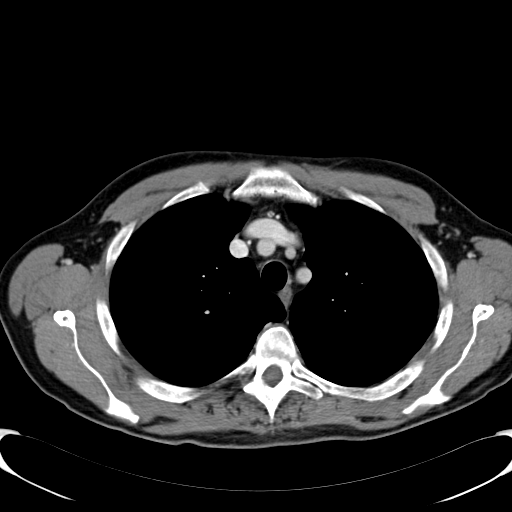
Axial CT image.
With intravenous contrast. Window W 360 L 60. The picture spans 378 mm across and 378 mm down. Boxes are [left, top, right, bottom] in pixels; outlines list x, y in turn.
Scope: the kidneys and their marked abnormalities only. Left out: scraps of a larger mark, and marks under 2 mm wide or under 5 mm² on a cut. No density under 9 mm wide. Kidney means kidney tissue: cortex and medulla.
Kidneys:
This slice is roughly 23 cm above the level of the kidney and shows no kidney.